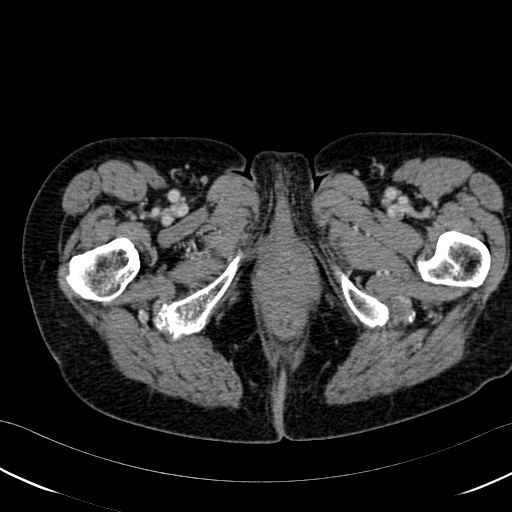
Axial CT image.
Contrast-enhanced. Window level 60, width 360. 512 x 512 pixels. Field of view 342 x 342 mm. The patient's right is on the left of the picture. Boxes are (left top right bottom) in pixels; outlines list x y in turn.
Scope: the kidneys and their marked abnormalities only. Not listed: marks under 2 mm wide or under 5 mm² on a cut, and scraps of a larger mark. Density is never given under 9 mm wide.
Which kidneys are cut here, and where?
This slice is about 19 cm below the level of the kidneys and shows no kidney.
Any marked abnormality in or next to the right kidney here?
No.
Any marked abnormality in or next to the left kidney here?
No.